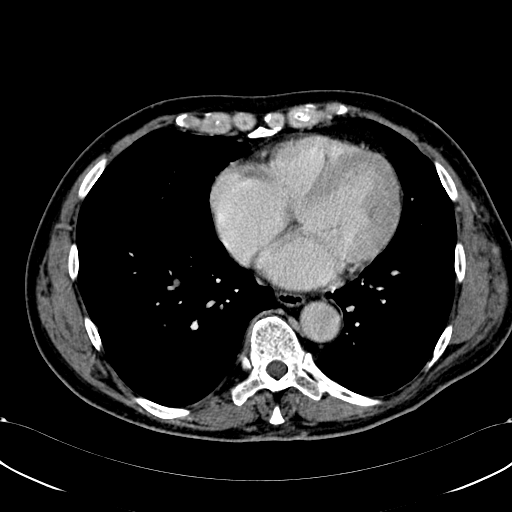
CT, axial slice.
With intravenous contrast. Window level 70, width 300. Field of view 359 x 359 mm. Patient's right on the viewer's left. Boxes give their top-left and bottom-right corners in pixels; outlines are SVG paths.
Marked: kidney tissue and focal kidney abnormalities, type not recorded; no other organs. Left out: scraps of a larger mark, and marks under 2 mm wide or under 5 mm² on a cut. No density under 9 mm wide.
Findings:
This slice is roughly 11 cm above the level of the kidneys and shows no kidney.